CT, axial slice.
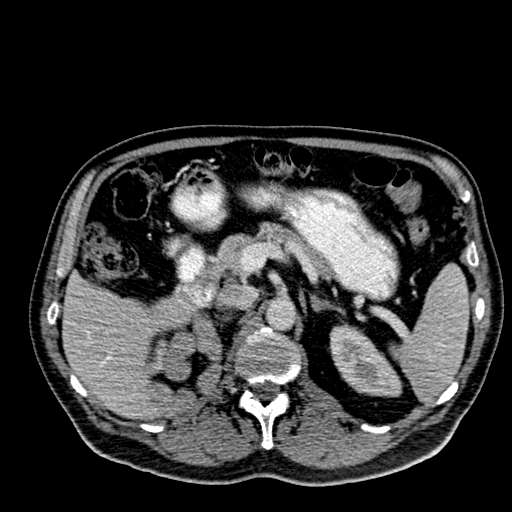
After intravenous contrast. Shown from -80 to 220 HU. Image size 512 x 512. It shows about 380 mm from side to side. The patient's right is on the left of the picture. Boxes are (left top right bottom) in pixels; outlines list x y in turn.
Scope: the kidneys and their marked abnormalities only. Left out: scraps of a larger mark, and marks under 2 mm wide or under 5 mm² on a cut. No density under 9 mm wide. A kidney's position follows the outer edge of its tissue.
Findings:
This cut lies at the very end of the right kidney. Left kidney tissue: outline (335 327 355 328 360 331 372 343 391 366 401 382 401 392 397 396 385 397 366 395 364 393 359 393 346 382 339 372 331 355 330 337 331 332), cut through its upper pole.
The left kidney shows no marked abnormality here.